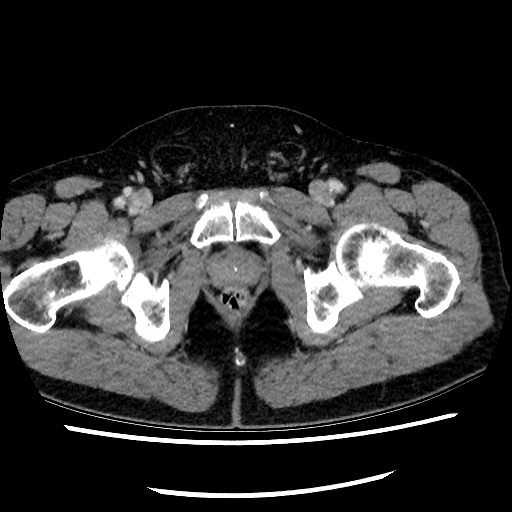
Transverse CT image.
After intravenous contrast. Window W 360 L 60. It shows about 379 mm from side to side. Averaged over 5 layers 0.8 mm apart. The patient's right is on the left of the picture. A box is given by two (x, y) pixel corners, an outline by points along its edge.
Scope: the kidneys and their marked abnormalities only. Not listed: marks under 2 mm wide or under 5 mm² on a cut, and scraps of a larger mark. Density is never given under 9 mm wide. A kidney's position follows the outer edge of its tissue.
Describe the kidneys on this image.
This slice is about 21 cm below the level of the kidneys and shows no kidney.